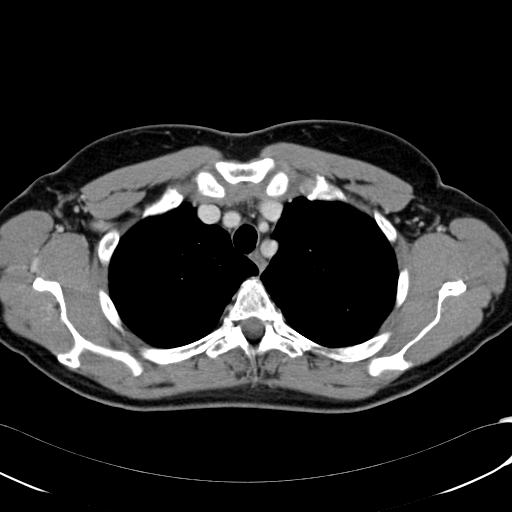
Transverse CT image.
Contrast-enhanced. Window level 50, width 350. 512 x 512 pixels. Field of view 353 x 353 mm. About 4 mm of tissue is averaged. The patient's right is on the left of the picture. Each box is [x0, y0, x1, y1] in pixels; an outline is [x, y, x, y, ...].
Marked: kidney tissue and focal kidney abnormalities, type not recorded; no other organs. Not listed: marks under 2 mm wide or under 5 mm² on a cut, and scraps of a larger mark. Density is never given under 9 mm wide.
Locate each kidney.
No kidney is on this slice, which lies roughly 22 cm above the level of the kidneys.
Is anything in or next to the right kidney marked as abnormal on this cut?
No.
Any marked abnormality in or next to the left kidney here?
No.